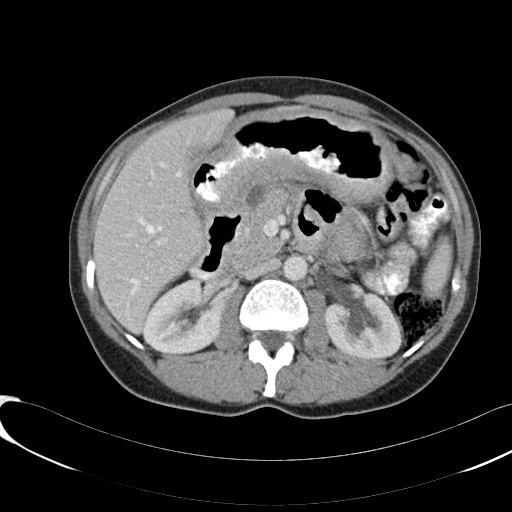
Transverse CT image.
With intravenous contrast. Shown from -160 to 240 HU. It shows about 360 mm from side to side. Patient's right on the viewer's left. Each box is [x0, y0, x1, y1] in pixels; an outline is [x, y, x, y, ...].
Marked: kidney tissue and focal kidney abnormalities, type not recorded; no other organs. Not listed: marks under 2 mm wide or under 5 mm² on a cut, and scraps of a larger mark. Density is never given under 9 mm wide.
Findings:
The right renal parenchyma is at [141, 278, 225, 356], cut through its middle third. Left kidney [324, 292, 403, 361]; the slice crosses its middle third.
No lesion is recorded in the left kidney on this cut.